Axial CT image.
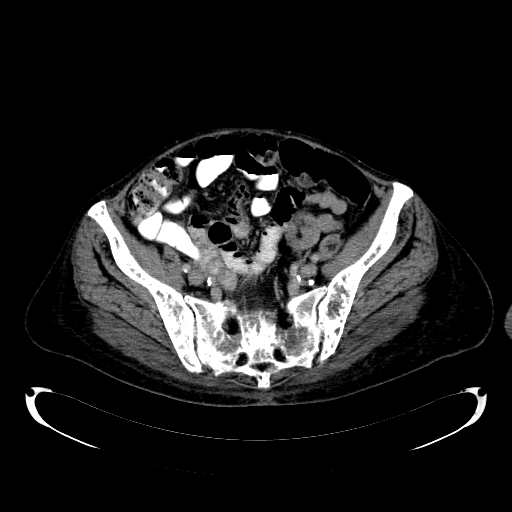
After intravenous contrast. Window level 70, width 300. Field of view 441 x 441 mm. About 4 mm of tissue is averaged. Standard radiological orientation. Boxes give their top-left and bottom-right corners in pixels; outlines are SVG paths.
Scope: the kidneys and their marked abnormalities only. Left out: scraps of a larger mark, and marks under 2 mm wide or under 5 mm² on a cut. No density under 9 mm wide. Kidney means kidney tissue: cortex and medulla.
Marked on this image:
The slice lies below the level of the kidneys, by about 4 cm; no kidney tissue is cut.